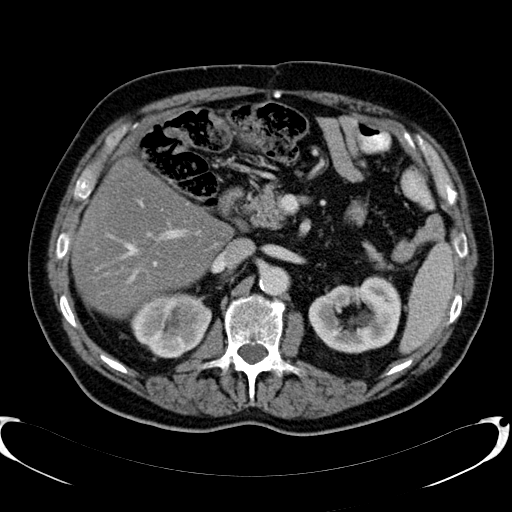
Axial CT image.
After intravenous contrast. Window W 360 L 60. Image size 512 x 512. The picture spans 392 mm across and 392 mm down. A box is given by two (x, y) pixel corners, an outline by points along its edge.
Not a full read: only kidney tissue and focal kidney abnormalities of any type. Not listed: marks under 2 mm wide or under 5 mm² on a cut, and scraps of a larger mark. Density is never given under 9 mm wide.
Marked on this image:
Right kidney tissue: outline (179, 295) (191, 295) (200, 299) (201, 302) (212, 312) (212, 319) (210, 320) (210, 323) (205, 331) (204, 336) (202, 337) (199, 344) (195, 347) (188, 351) (185, 351) (177, 358) (157, 357) (149, 349) (148, 346) (141, 344) (137, 340) (132, 328) (133, 316) (140, 309) (142, 304) (148, 302) (155, 296) (176, 296) (176, 299) (177, 300), at the level of its upper third. Left kidney tissue: outline (371, 277) (384, 278) (386, 281) (391, 282) (394, 288) (397, 290) (398, 295) (400, 296) (401, 313) (396, 333) (394, 334) (391, 342) (389, 342) (387, 345) (376, 347) (375, 349) (361, 351) (360, 353) (347, 353) (346, 351) (333, 349) (332, 347) (325, 344) (317, 336) (315, 330) (312, 327) (309, 318) (309, 310) (312, 303) (320, 296) (326, 295) (330, 291) (335, 289) (337, 286) (347, 286) (353, 290) (357, 290) (367, 278).
No focal lesion is recorded in either kidney on this cut.